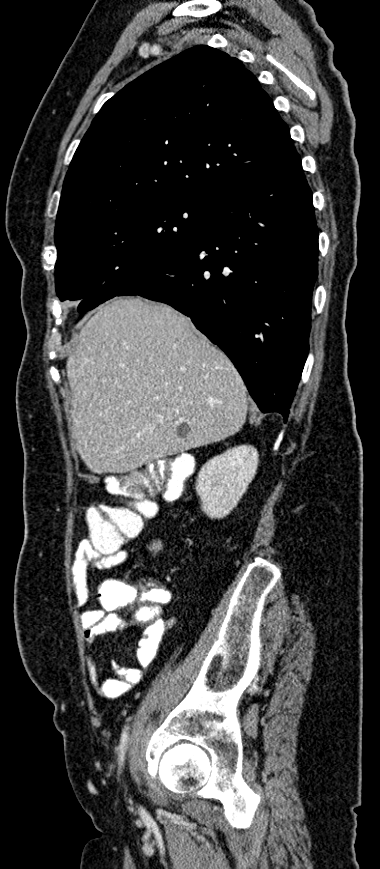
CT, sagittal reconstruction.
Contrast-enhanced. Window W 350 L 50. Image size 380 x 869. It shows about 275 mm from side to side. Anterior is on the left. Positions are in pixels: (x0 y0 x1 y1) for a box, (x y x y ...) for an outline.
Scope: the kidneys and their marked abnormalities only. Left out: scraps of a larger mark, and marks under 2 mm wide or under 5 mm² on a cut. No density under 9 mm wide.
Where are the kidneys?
Right kidney tissue: outline (241 445 253 446 257 449 260 461 258 464 256 474 245 492 241 503 237 506 235 510 226 518 218 521 213 520 209 518 200 508 199 503 202 500 197 494 196 476 202 470 202 467 209 460 231 448).
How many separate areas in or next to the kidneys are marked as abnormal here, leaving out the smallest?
None.
No lesion is recorded in the right kidney on this cut.